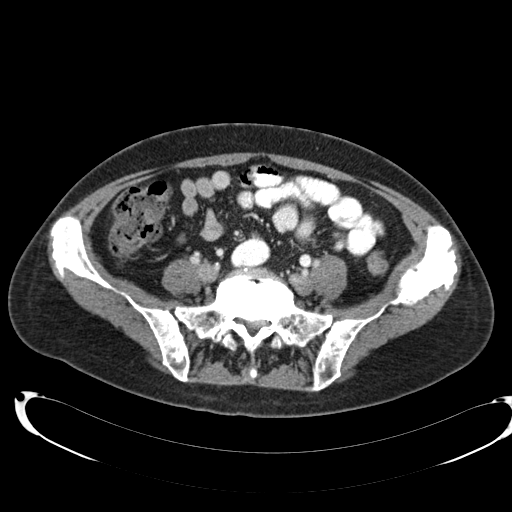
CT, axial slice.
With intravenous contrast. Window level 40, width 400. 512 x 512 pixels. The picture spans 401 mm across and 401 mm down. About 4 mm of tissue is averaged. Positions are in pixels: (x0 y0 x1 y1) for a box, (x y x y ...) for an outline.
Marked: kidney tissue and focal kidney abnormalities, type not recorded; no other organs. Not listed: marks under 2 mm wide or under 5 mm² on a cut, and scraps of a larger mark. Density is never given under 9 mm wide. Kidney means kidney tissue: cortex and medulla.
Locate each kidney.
No kidney is on this slice, which lies roughly 3 cm below the level of the kidneys.
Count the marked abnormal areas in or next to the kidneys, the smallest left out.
None.